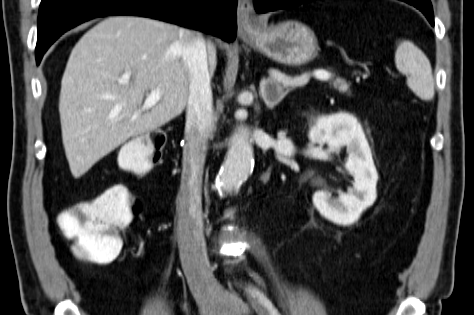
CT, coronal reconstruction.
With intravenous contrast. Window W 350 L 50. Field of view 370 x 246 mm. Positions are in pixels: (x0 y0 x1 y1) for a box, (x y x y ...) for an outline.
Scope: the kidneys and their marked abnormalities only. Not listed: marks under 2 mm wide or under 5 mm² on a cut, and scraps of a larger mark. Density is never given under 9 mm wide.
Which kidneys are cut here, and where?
The right kidney is absent. Left kidney (307 110 380 228).
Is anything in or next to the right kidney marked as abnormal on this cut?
No.
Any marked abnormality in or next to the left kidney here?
Yes. The left kidney has an abnormality of 5 x 5 mm, medial upper pole, at (308 120 316 128).